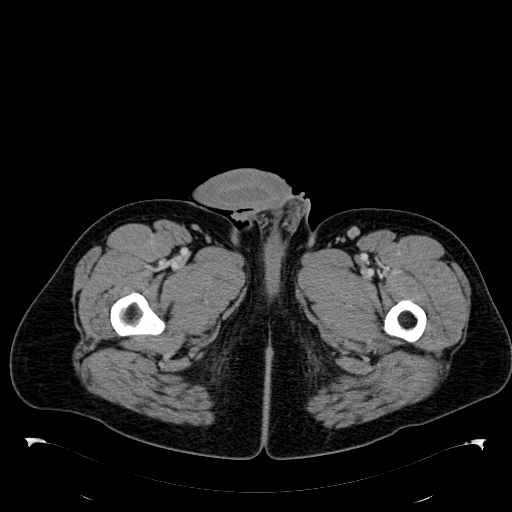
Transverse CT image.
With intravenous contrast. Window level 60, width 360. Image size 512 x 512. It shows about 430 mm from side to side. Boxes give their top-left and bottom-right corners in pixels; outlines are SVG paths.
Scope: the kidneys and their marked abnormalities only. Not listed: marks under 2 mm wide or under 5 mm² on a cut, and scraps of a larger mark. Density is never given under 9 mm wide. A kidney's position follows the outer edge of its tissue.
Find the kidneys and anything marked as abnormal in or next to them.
The slice lies below the level of the kidneys, by about 29 cm; no kidney tissue is cut.